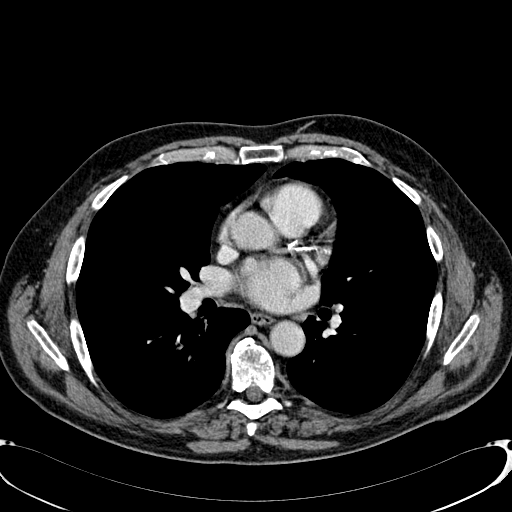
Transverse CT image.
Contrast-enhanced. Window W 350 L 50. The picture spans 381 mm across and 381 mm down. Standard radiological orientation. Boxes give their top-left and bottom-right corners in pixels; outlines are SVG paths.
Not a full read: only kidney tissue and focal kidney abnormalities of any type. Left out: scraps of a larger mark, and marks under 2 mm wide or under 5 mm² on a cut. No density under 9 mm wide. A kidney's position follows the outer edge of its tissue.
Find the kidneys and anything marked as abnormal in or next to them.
This slice is roughly 16 cm above the level of the kidneys and shows no kidney.